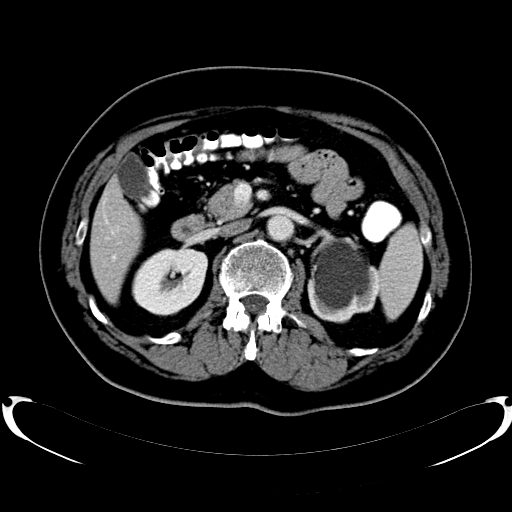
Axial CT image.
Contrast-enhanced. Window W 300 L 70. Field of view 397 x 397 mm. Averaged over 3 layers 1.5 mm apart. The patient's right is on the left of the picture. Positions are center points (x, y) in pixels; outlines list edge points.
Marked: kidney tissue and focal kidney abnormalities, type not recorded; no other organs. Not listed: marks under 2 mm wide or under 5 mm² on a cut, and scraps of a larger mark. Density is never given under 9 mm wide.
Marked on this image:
Right kidney tissue: outline (185, 249) (193, 249) (199, 252) (203, 252) (202, 253) (207, 256) (208, 267) (201, 292) (188, 306) (182, 308) (174, 314) (161, 316) (153, 314) (150, 311) (147, 311) (138, 303) (137, 299) (135, 298) (135, 279) (137, 278) (139, 270) (148, 259) (162, 250) (175, 250) (180, 252). Left kidney tissue: outline (374, 268) (378, 276) (378, 295) (376, 302) (370, 311) (361, 312) (348, 322) (333, 322) (321, 319) (312, 310) (307, 291) (307, 284) (309, 280) (312, 279) (315, 281) (316, 288) (320, 296) (325, 301) (336, 306) (343, 307) (348, 305) (362, 289).
No focal abnormality is marked in either kidney on this image.